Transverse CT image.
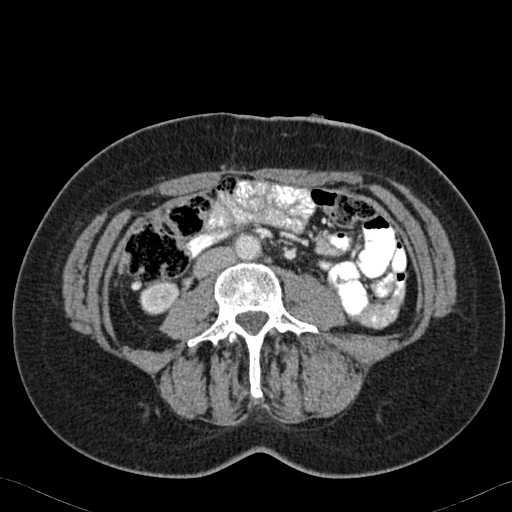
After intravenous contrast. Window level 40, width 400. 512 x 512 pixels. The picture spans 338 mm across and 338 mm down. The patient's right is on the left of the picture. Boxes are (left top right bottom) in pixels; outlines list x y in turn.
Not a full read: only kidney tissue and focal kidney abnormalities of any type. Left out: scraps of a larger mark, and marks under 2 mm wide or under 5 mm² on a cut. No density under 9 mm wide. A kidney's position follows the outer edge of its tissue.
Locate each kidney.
Right kidney tissue: (138 279 180 316), at the level of its lower pole. No left kidney on this image.
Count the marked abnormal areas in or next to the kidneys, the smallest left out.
None.
The right kidney shows no marked abnormality here.